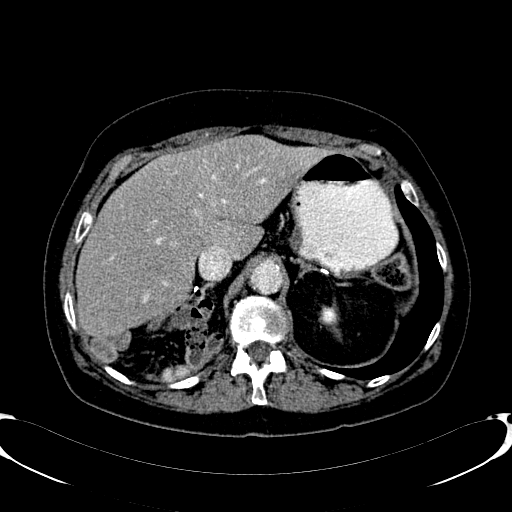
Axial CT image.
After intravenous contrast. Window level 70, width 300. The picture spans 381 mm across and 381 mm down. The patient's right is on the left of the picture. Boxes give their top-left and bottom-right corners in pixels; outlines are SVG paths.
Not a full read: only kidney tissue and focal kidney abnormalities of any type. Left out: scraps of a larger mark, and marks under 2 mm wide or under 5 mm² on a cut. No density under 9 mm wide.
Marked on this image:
The right kidney is not seen on this cut. The left renal parenchyma is at x1=318 y1=304 x2=339 y2=326; the slice crosses its upper third.
No focal abnormality is marked in the left kidney on this image.